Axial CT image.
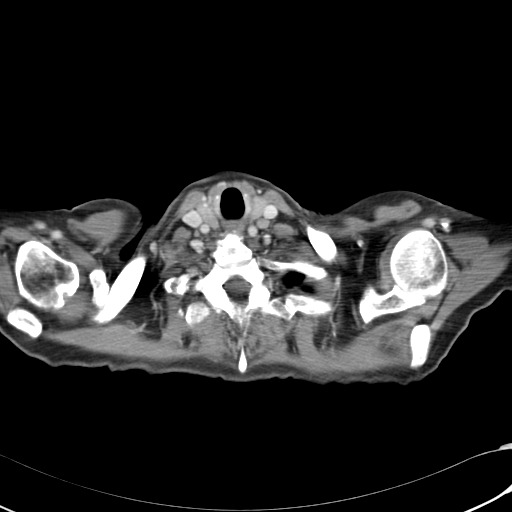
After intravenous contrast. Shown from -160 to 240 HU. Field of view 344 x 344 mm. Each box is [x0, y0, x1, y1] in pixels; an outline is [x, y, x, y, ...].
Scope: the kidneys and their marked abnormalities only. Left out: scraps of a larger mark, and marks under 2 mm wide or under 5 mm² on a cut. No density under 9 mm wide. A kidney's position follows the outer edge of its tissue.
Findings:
No kidney is on this slice, which lies about 24 cm above the level of the kidneys.